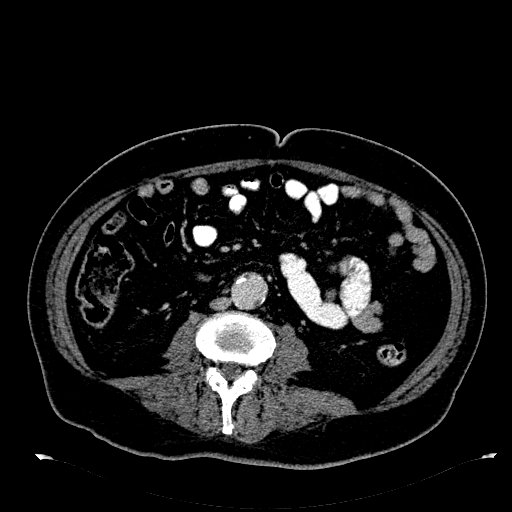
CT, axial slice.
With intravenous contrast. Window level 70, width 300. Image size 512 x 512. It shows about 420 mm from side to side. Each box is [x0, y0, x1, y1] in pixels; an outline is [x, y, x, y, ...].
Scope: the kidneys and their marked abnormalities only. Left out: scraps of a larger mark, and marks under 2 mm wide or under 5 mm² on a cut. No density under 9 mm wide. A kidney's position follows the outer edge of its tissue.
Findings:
This slice is less than 3 cm below the level of the kidneys and shows no kidney.